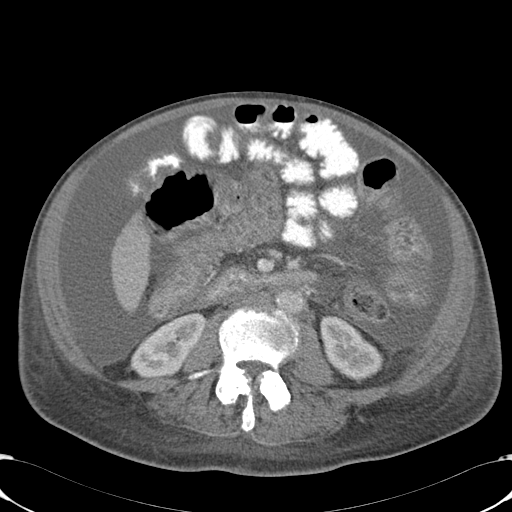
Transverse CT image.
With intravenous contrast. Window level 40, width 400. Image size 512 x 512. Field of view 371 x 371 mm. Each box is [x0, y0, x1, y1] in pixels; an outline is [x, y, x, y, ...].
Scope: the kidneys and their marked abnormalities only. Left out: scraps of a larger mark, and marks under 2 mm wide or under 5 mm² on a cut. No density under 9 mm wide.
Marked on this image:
Right kidney tissue: outline [193, 313, 199, 313, 206, 319, 206, 327, 204, 328, 199, 341, 190, 350, 188, 357, 182, 364, 182, 367, 179, 369, 177, 373, 167, 375, 166, 377, 141, 377, 132, 368, 132, 356, 137, 351, 139, 345, 150, 335, 155, 333, 160, 327, 173, 322, 179, 317, 192, 315], at the level of its lower pole. Left kidney tissue: outline [328, 318, 336, 318, 351, 326, 366, 342, 376, 350, 380, 357, 380, 366, 377, 372, 365, 377, 350, 377, 343, 374, 331, 362, 328, 357, 322, 338, 322, 325, 323, 322], cut through its lower pole.
No focal abnormality is marked in either kidney on this image.